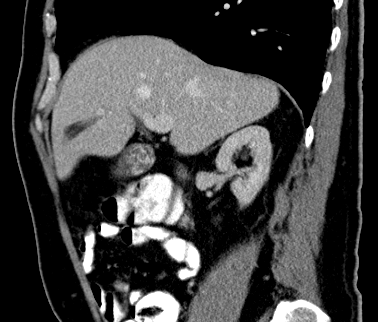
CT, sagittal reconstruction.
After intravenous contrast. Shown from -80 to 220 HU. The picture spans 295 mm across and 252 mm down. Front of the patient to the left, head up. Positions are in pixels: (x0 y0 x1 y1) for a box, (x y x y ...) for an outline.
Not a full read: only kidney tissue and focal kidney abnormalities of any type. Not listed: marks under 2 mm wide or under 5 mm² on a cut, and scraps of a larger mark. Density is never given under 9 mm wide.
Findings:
The right renal parenchyma is at (214 123 274 206).
No focal abnormality is marked in the right kidney on this image.